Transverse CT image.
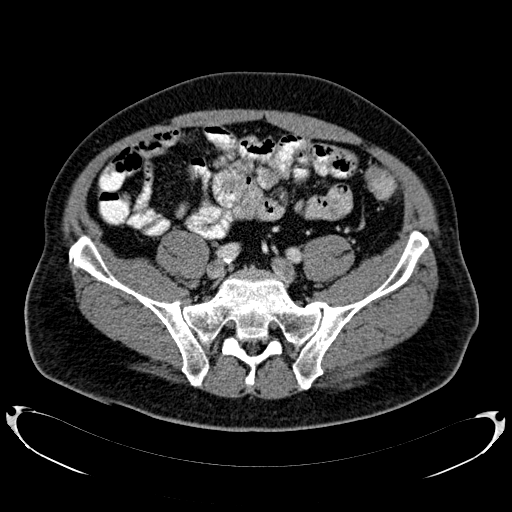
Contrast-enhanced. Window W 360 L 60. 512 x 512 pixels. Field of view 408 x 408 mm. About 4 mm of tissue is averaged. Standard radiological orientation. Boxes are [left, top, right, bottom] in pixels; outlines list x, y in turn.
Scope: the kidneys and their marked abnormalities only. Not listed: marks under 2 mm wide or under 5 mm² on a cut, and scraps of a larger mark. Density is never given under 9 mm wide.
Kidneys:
This slice is roughly 4 cm below the level of the kidneys and shows no kidney.